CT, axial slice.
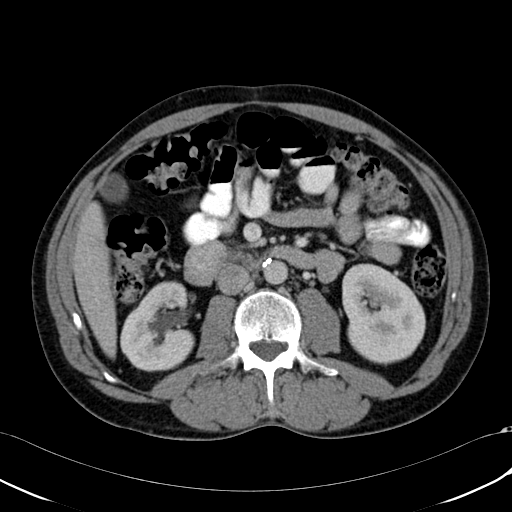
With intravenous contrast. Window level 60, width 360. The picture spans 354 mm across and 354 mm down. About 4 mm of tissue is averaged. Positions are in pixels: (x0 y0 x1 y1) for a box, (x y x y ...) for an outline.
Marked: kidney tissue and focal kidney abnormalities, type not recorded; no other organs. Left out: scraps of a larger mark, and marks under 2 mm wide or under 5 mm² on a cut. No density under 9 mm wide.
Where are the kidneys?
Right kidney tissue: outline (165 281 172 281 183 285 187 292 187 306 186 308 179 308 179 305 174 298 173 300 163 300 158 303 158 309 154 313 153 319 147 324 150 332 154 335 152 343 156 347 158 347 164 344 166 339 165 338 168 333 179 330 186 330 193 335 194 345 189 355 172 369 154 371 141 370 140 368 136 368 138 366 127 357 122 350 120 345 120 337 123 331 124 324 129 315 138 307 157 284), cut through its mid portion. Left kidney tissue: outline (358 264 374 264 375 266 384 269 398 278 414 294 426 315 425 331 420 343 412 354 401 360 390 363 376 363 364 357 352 346 349 341 348 329 350 326 350 320 343 306 343 281 347 271 352 266).
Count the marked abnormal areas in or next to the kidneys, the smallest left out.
None to list on this cut.
No focal abnormality is marked in the left kidney on this image.